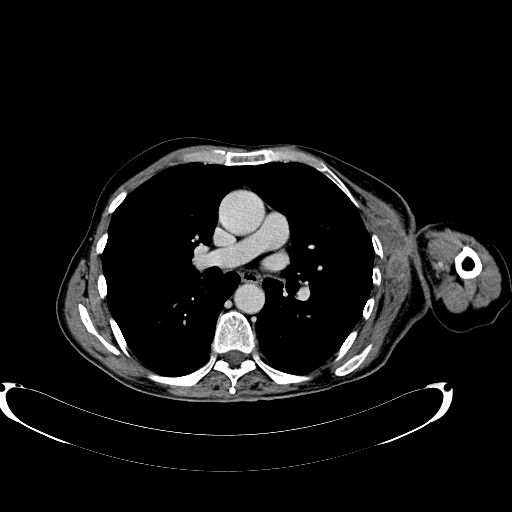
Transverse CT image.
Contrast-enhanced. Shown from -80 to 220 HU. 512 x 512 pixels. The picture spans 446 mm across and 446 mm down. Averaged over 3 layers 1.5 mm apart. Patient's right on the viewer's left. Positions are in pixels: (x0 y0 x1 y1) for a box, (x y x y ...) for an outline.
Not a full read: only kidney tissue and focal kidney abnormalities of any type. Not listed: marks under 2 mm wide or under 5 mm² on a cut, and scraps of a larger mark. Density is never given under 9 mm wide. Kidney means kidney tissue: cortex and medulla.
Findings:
The slice lies above the level of the kidneys, by roughly 16 cm; no kidney tissue is cut.